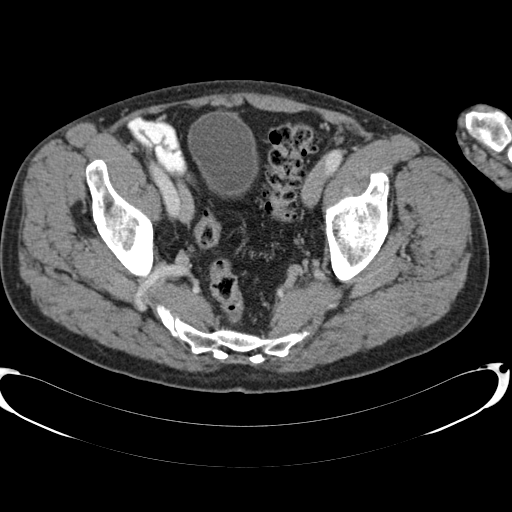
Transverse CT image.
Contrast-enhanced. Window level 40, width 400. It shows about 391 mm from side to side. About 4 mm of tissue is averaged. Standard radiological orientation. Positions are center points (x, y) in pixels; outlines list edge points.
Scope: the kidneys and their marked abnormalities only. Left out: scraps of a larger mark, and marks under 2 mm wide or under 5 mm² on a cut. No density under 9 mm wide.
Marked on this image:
This slice is roughly 12 cm below the level of the kidneys and shows no kidney.